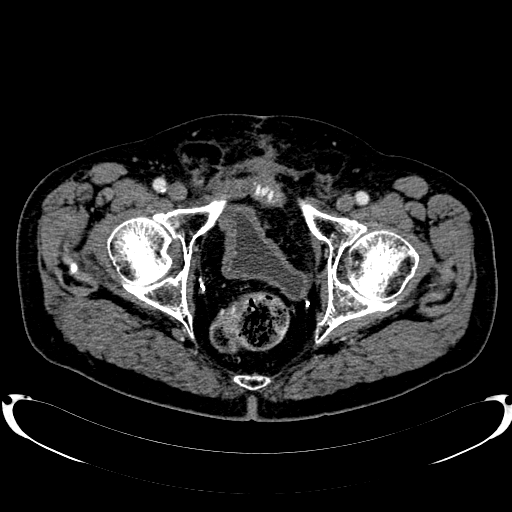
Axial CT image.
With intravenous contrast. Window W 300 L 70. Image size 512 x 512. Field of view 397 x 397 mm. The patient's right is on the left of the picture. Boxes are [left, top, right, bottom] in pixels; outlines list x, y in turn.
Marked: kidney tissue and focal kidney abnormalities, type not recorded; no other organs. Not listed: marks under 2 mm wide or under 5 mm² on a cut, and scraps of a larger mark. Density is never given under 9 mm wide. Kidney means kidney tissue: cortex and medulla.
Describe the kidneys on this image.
The slice lies below the level of the kidneys, by about 16 cm; no kidney tissue is cut.